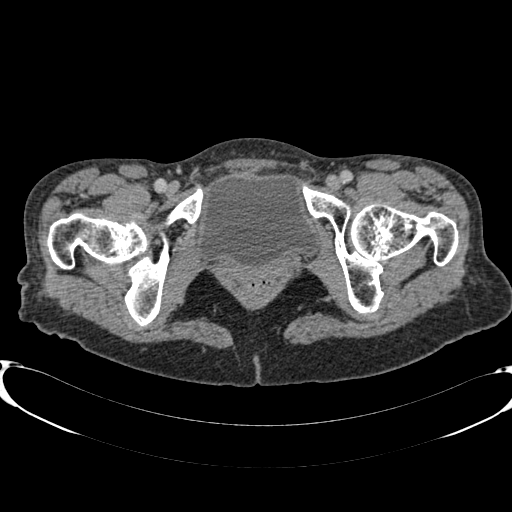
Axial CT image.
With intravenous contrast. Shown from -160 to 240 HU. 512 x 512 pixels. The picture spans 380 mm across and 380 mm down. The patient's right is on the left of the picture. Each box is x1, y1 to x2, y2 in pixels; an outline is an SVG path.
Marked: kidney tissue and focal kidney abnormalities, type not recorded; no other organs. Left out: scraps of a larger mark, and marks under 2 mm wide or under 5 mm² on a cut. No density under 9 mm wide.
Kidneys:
No kidney is on this slice, which lies about 16 cm below the level of the kidneys.